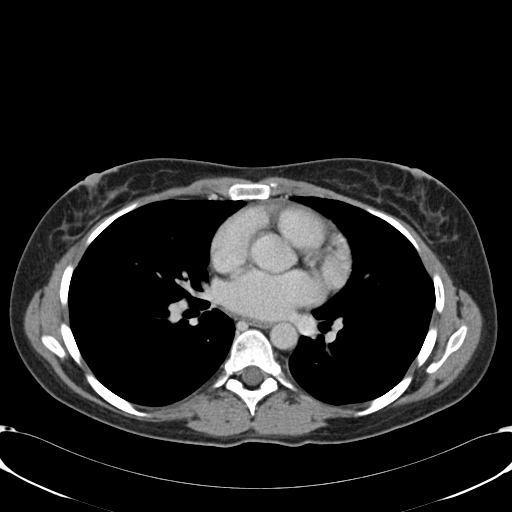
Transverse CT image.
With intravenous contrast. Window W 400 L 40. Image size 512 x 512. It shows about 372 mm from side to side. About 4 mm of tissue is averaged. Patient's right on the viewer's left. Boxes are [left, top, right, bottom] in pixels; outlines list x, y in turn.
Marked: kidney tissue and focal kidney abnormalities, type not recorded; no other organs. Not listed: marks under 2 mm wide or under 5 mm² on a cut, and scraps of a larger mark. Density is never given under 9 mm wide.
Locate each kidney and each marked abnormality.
No kidney is on this slice, which lies about 9 cm above the level of the kidneys.